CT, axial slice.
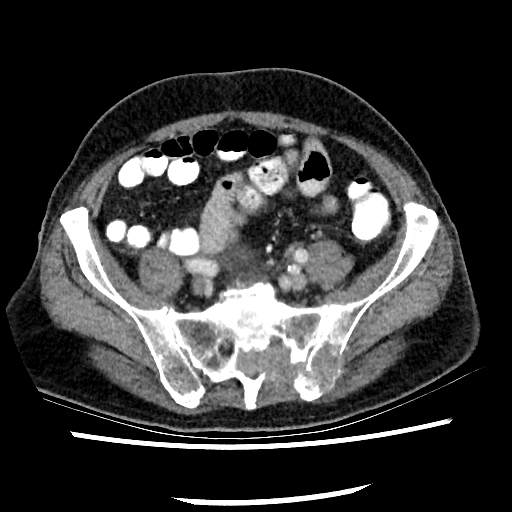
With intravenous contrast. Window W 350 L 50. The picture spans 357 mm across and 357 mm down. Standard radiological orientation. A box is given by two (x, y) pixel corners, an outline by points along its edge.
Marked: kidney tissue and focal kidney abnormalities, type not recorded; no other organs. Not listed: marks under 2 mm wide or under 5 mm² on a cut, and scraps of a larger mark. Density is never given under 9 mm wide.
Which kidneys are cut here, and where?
This slice is roughly 3 cm below the level of the kidneys and shows no kidney.
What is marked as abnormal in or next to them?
None.